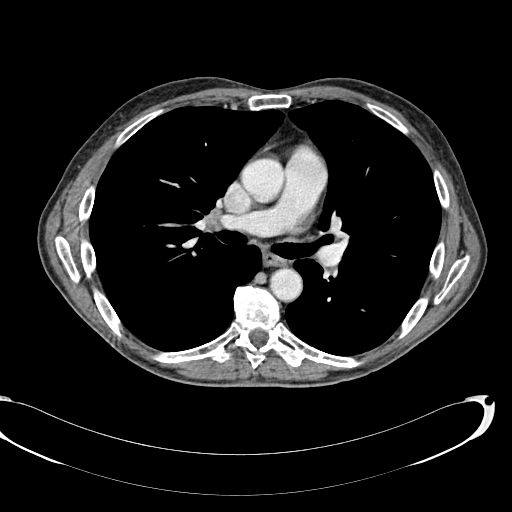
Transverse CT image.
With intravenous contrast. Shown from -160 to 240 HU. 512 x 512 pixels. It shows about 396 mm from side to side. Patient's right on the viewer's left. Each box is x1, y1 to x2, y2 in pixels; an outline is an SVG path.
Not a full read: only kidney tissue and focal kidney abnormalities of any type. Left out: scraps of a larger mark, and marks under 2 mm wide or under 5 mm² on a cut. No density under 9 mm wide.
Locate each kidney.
No kidney is on this slice, which lies roughly 14 cm above the level of the kidney.
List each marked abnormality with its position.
None.